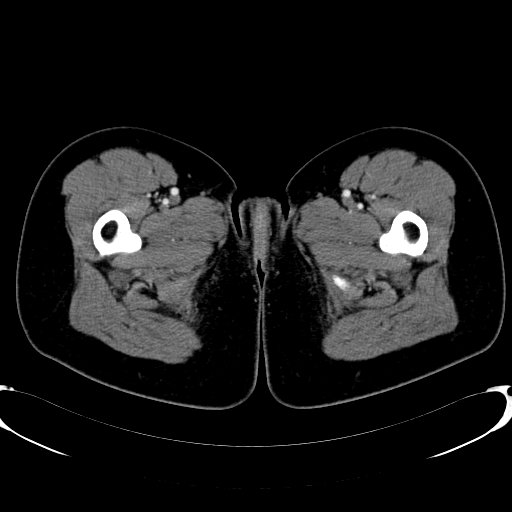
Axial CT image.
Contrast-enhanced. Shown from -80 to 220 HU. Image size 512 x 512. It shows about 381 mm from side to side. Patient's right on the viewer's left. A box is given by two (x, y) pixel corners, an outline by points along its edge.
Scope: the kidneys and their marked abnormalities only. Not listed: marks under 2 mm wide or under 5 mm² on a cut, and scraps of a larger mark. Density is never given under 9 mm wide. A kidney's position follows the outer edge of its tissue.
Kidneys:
The slice lies below the level of the kidneys, by about 22 cm; no kidney tissue is cut.